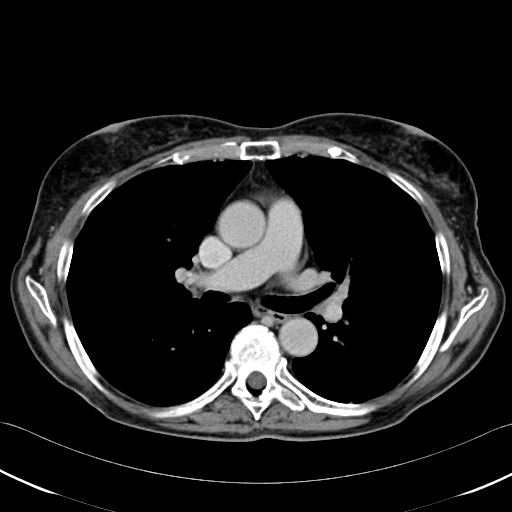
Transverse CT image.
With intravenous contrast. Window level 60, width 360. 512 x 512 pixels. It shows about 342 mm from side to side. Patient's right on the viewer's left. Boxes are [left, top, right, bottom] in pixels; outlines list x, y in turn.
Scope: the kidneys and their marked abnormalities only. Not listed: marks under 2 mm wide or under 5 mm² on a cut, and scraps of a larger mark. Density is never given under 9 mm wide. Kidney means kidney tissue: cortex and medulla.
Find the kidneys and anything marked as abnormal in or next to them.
No kidney is on this slice, which lies roughly 15 cm above the level of the kidneys.